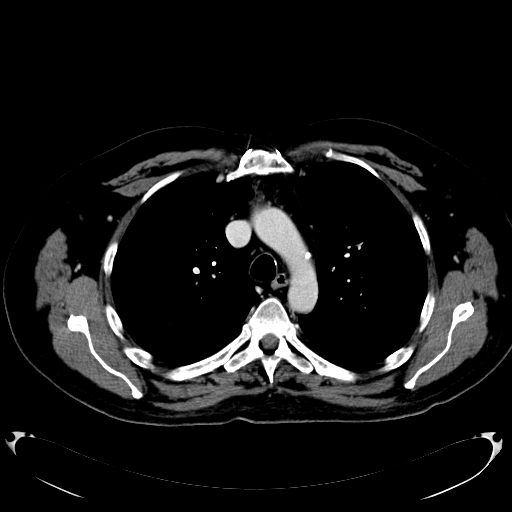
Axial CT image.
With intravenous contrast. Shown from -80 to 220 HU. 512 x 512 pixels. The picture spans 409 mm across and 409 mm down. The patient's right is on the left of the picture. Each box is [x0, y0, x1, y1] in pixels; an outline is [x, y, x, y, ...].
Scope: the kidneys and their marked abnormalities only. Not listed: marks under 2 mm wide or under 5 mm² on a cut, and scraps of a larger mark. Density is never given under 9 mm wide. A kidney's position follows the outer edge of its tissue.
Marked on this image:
The slice lies above the level of the kidneys, by about 17 cm; no kidney tissue is cut.